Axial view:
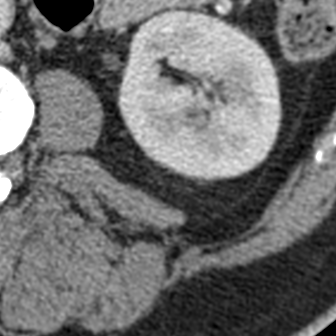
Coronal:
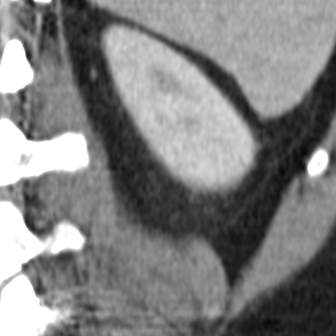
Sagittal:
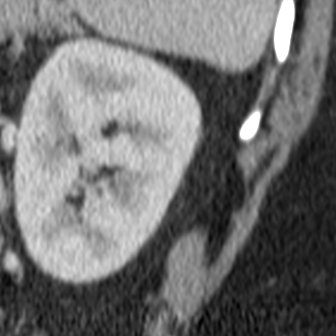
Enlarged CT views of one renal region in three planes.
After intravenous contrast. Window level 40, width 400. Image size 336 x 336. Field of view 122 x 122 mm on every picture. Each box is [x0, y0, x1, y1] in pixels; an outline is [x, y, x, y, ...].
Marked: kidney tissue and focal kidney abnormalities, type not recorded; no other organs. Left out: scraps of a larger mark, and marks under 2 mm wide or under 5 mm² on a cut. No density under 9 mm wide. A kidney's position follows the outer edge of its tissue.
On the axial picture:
The left renal parenchyma is at [117, 8, 285, 181].
The left kidney shows no marked lesion here.
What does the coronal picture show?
The left renal parenchyma is at [101, 22, 259, 190].
No lesion is recorded in the left kidney on this cut.
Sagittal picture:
Left kidney [13, 38, 202, 290].
No lesion is recorded in the left kidney on this cut.